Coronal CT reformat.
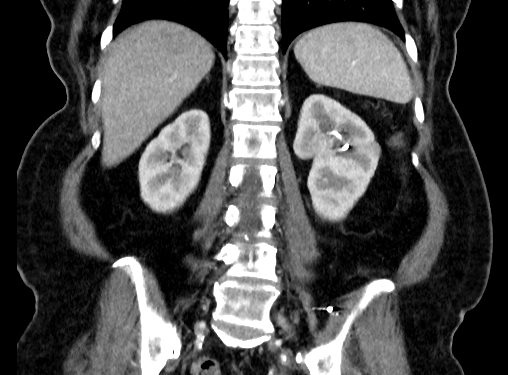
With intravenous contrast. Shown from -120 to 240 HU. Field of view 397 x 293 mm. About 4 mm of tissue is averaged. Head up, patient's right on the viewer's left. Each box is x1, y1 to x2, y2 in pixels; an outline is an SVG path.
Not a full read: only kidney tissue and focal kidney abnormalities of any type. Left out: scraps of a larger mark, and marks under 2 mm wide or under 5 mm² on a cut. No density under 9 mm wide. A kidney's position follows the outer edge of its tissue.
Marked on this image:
Right kidney tissue: outline M192 108L201 109L204 111L209 119L210 124L209 147L206 153L205 163L202 168L200 178L196 188L181 205L172 211H155L142 198L139 180L140 160L148 144L159 135L166 125L172 123L180 114Z. Left kidney tissue: outline M314 93H321L333 98L346 108L357 114L370 128L374 135L375 142L378 144L380 149L379 163L365 193L357 201L346 217L341 221H330L324 219L317 214L312 202L310 191L308 189V178L313 164L314 157L312 156L307 159H301L296 154L294 149V140L298 129L302 106L307 97Z.
No focal abnormality is marked in either kidney on this image.